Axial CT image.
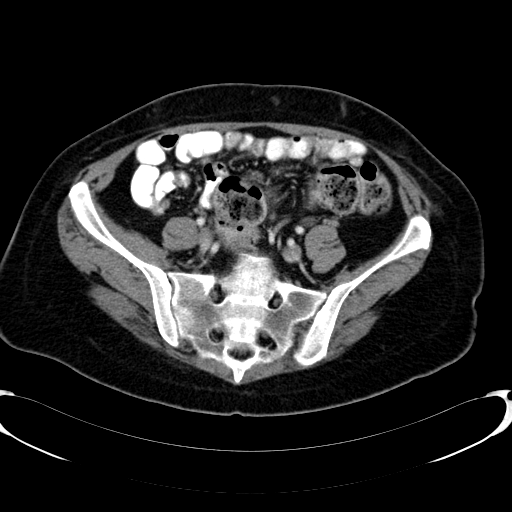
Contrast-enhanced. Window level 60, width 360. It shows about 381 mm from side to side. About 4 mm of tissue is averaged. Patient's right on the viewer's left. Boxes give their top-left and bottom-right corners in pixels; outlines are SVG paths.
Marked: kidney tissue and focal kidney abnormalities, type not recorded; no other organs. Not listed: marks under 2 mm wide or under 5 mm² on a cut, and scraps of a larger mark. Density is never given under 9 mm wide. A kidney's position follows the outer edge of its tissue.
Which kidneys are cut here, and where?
No kidney is on this slice, which lies about 7 cm below the level of the kidneys.
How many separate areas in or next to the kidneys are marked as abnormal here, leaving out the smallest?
None.